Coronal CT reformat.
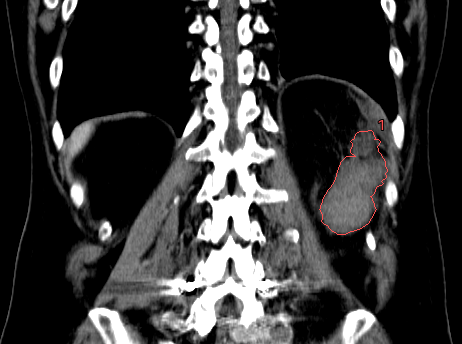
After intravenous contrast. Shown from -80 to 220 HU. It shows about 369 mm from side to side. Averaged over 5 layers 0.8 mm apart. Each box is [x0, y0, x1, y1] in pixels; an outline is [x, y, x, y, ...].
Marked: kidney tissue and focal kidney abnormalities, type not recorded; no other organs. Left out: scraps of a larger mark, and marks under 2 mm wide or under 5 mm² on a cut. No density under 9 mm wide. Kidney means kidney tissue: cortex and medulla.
No right kidney on this image. On the left, this cut meets only the focal lesion; it joins the kidney tissue on other slices.
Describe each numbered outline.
1. Focal lesion of the left kidney, 85 x 41 mm.